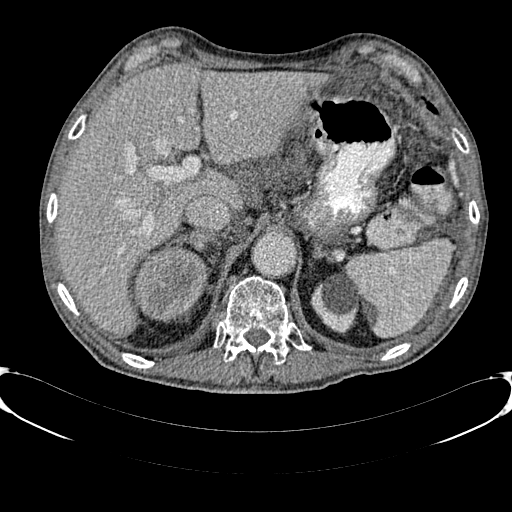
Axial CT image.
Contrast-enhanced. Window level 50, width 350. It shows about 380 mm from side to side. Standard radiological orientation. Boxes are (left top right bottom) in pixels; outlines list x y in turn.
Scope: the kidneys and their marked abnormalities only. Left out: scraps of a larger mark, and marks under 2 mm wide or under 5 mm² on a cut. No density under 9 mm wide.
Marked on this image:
The right renal parenchyma is at (134 246 206 320). Left kidney tissue: outline (321 284 322 285 320 290 320 293 323 302 325 306 334 314 344 315 352 311 355 308 357 302 359 303 356 316 353 320 350 328 346 332 338 333 328 329 318 318 314 311 311 304 311 299 316 288), at the level of its upper pole.
[{"finding": "lesion", "kidney": "left", "site": "anterior part", "size": "32 x 29 mm", "density": "average density 5 HU, near water density", "location": "outline (335 273 348 274 354 281 357 289 358 300 356 307 353 311 345 315 335 315 330 312 325 307 320 294 320 289 324 280)"}]
No focal abnormality is marked in the right kidney on this image.